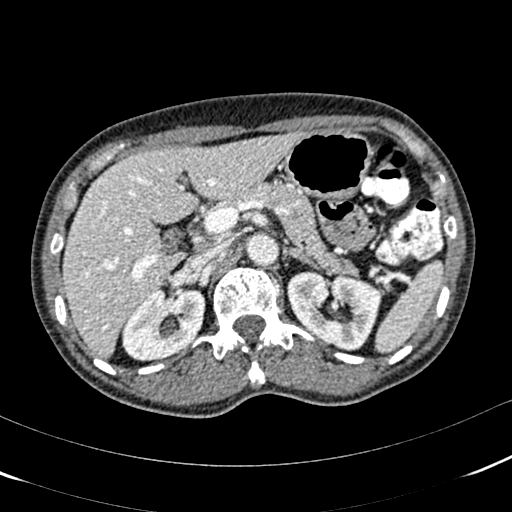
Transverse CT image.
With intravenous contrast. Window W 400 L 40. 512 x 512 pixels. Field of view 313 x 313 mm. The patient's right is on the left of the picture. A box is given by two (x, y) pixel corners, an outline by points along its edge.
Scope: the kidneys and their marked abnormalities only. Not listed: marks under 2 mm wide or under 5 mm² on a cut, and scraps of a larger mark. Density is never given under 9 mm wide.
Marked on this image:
Right kidney tissue: (122, 289)-(207, 362). The left renal parenchyma is at (286, 271)-(383, 353).
No abnormality is recorded in either kidney on this cut.